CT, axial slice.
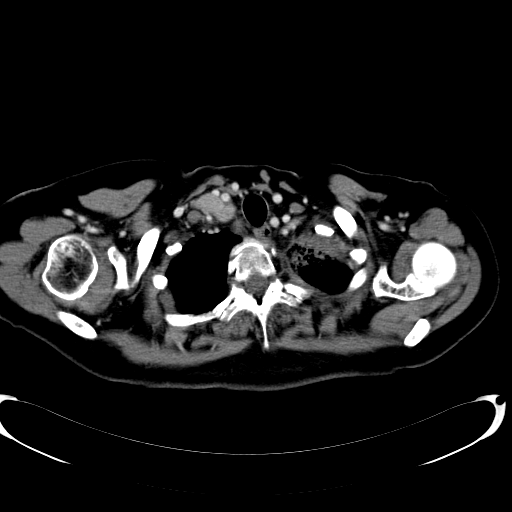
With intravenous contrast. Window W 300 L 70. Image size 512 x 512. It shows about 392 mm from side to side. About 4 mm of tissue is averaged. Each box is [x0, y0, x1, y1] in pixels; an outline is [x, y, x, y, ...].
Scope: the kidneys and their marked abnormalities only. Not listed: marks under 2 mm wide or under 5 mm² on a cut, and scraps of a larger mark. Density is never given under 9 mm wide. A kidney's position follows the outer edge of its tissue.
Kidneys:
The slice lies above the level of the kidneys, by about 24 cm; no kidney tissue is cut.